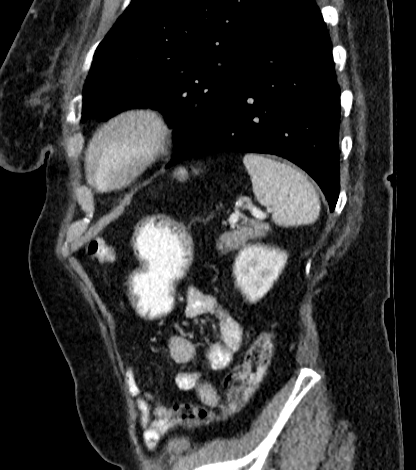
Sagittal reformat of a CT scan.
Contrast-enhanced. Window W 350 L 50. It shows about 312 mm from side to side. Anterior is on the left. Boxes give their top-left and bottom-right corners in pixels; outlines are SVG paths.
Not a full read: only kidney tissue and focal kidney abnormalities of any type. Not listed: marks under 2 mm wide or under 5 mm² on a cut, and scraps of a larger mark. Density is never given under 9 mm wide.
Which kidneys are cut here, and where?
Left kidney tissue: x1=231 y1=243 x2=289 y2=302.
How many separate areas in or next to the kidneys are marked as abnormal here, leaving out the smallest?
None.
The left kidney shows no marked focal abnormality here.